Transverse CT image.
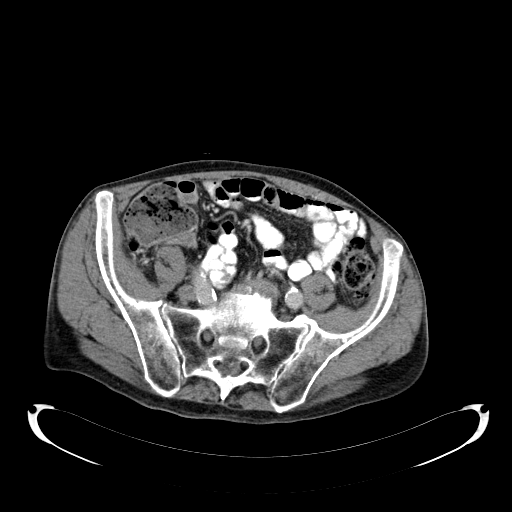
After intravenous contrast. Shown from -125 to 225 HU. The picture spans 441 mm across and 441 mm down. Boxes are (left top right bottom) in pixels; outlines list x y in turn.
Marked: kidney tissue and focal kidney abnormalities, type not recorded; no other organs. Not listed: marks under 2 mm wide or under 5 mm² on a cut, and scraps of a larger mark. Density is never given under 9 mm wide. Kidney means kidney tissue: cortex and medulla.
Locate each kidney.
No kidney is on this slice, which lies roughly 3 cm below the level of the kidneys.
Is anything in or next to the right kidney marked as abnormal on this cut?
No.
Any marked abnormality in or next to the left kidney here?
No.